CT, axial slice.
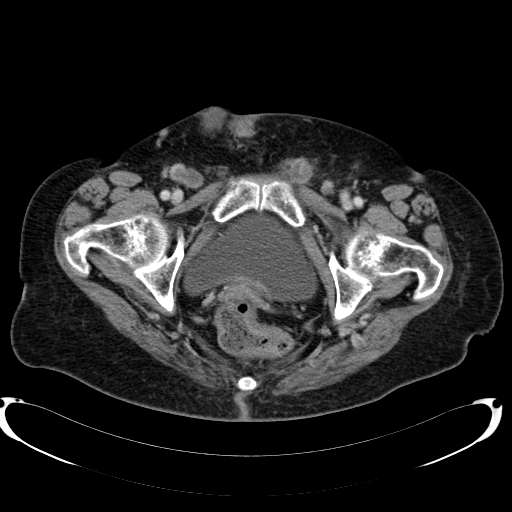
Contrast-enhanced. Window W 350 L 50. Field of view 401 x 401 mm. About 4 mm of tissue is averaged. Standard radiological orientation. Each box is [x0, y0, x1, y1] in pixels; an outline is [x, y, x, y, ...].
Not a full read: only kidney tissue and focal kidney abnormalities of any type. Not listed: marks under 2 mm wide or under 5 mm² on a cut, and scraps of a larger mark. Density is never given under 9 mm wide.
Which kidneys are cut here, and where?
This slice is about 15 cm below the level of the kidneys and shows no kidney.
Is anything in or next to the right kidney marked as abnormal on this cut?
No.
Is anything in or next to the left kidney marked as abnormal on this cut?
No.